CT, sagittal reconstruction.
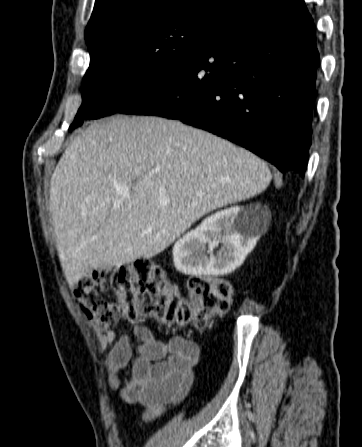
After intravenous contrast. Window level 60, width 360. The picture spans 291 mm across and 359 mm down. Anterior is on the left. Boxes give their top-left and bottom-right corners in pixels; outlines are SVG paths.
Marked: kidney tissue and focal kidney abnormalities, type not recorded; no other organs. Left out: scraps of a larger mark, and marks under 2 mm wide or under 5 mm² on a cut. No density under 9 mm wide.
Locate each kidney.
Right kidney tissue: outline M239 205L242 206L236 219L234 220V226L246 238L256 237L258 235L261 236L252 252L247 256V258L240 267L227 275H185L179 271L174 265L172 249L174 242L187 232L195 228L204 219L216 213H219L227 207H237Z.
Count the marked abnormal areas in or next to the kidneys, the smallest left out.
One.
Abnormality of the right kidney, posterior part, 32 mm, at x1=232 y1=201 x2=271 y2=239; about 10 HU inside, near water density, lower than the kidney tissue beside it (about 105 HU).